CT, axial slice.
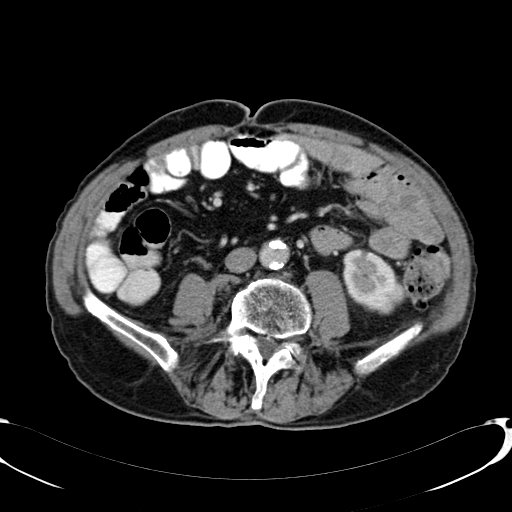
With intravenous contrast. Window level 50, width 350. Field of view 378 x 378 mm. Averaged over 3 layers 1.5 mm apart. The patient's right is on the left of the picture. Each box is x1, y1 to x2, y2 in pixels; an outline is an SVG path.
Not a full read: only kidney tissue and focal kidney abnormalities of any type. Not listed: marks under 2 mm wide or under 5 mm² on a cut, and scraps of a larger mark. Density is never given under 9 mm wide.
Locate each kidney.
No right kidney on this image. Left kidney x1=342 y1=247 x2=406 y2=315, cut through its lower pole.
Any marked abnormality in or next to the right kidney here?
No.
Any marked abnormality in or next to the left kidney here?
Yes. The left kidney has a focal lesion of 7 mm, anterior part, at x1=360 y1=247 x2=370 y2=259.